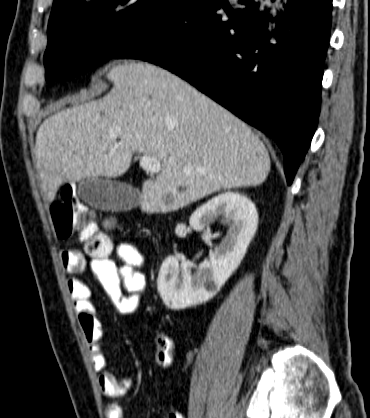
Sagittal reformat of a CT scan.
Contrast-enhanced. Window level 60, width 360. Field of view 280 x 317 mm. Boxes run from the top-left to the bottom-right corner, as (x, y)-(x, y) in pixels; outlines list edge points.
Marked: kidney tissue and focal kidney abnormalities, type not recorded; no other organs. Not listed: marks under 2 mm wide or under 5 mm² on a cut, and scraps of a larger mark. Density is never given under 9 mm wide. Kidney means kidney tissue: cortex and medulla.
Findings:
The right renal parenchyma is at (155, 190)-(260, 311).
| Finding and side | Description | Size on this cut | Attenuation | Position |
|---|---|---|---|---|
| lesion, right kidney | posterior part | 11 by 8 mm | - | (203, 278)-(218, 294) |